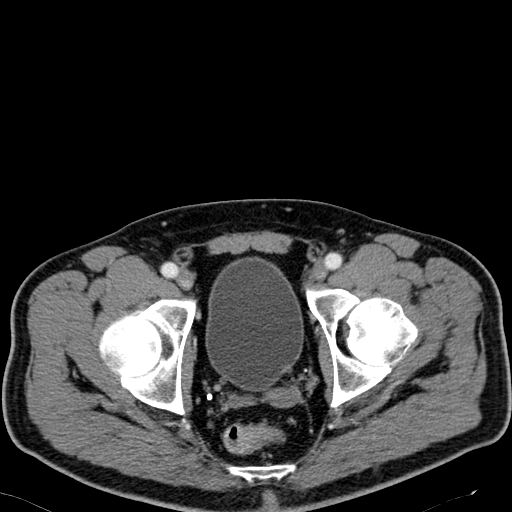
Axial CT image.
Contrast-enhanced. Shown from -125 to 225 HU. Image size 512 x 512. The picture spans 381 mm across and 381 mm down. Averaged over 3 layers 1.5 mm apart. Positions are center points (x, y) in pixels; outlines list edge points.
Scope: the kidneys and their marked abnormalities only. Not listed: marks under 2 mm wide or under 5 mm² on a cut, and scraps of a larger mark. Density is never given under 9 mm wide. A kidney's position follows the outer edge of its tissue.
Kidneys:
No kidney is on this slice, which lies roughly 19 cm below the level of the kidneys.